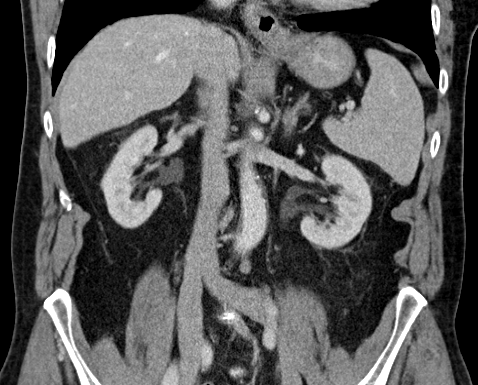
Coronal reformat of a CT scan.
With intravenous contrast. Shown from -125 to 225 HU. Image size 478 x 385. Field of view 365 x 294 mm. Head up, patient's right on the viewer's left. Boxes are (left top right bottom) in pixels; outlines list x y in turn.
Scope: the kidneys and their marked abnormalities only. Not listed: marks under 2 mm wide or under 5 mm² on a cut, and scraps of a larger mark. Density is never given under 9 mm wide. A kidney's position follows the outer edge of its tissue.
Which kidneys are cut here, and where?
Right kidney tissue: outline (145 126 152 126 155 128 156 142 151 153 145 157 142 160 142 162 134 169 132 175 133 189 131 191 130 197 132 200 136 202 141 201 146 197 147 193 151 189 159 188 162 191 162 200 159 206 145 223 137 228 126 228 118 223 109 212 107 201 102 188 102 181 110 163 122 144 137 130). Left kidney tissue: outline (326 155 340 155 350 161 357 168 367 182 371 191 372 198 370 214 359 232 348 243 333 249 322 247 318 244 311 244 309 238 317 238 319 237 316 235 306 236 302 232 302 229 318 230 325 227 329 227 336 222 338 217 338 212 333 203 333 198 339 196 342 193 343 190 340 185 328 181 325 177 321 167 321 161).
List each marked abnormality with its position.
- Lesion of the left kidney, at (302 221 325 232); seen only at its margin on this cut.
No focal abnormality is marked in the right kidney on this image.